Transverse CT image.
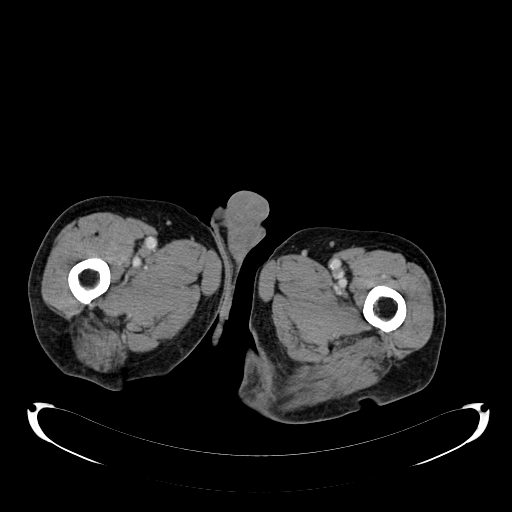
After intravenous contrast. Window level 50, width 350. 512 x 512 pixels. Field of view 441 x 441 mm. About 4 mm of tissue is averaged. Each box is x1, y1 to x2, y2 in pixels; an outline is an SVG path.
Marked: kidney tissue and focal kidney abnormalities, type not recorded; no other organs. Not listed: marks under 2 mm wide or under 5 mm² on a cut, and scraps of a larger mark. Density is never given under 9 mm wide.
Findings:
No kidney is on this slice, which lies roughly 23 cm below the level of the kidneys.